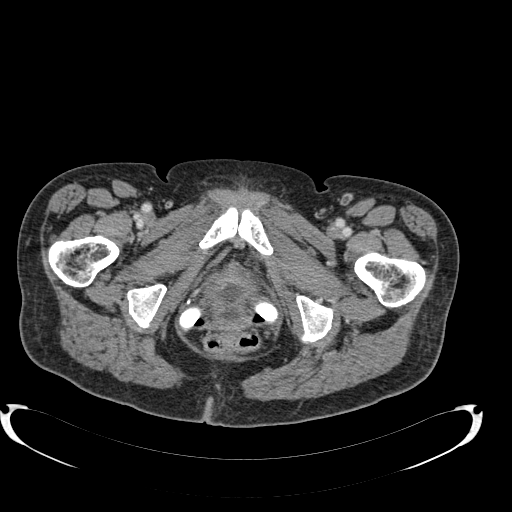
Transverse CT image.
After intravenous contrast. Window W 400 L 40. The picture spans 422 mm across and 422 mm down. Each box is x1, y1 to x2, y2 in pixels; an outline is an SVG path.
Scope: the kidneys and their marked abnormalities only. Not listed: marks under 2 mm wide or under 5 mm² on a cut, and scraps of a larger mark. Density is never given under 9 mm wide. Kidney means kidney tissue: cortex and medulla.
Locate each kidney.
This slice is roughly 22 cm below the level of the kidneys and shows no kidney.
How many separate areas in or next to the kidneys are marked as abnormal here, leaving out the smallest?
None.